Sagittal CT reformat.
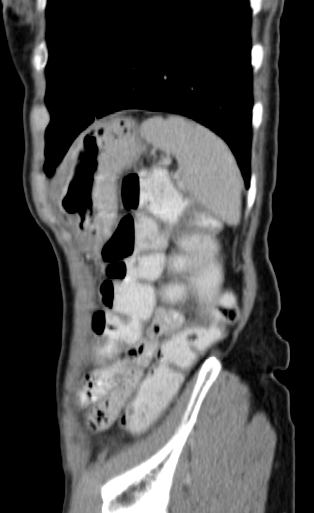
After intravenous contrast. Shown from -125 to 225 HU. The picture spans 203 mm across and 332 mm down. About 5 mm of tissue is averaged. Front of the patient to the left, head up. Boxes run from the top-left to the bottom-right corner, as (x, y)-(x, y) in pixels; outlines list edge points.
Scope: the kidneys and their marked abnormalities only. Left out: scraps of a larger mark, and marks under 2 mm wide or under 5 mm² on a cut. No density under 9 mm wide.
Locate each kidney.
Left kidney tissue: outline (201, 260) (214, 261) (219, 266) (222, 272) (221, 290) (216, 295) (210, 297) (207, 300) (200, 300) (198, 296) (199, 294) (196, 293) (193, 288) (193, 275).
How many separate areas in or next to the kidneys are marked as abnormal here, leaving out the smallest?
None.
The left kidney shows no marked focal lesion here.